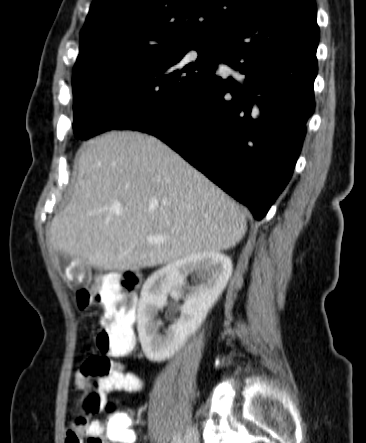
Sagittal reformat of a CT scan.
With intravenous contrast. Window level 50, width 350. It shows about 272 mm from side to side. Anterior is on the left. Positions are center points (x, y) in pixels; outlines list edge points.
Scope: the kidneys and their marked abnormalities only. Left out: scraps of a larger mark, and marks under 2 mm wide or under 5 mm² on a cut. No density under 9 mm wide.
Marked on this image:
Right kidney tissue: outline (200, 252) (222, 252) (229, 258) (232, 264) (232, 273) (222, 292) (210, 307) (202, 324) (181, 344) (175, 355) (166, 360) (152, 361) (146, 356) (141, 342) (138, 338) (138, 322) (136, 318) (136, 312) (139, 307) (139, 300) (142, 293) (142, 289) (147, 278) (160, 268) (164, 268) (174, 261).
No focal abnormality is recorded in the right kidney on this cut.